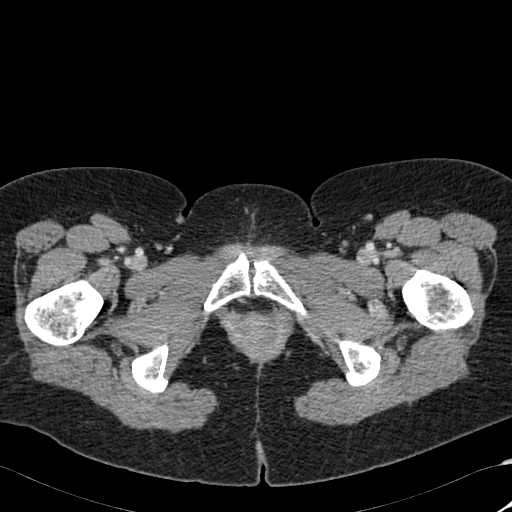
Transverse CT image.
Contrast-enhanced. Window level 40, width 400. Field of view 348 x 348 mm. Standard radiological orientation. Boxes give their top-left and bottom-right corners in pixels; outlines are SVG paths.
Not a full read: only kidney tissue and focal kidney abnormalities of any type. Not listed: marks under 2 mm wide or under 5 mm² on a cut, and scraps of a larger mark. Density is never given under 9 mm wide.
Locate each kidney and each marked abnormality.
This slice is about 18 cm below the level of the kidneys and shows no kidney.